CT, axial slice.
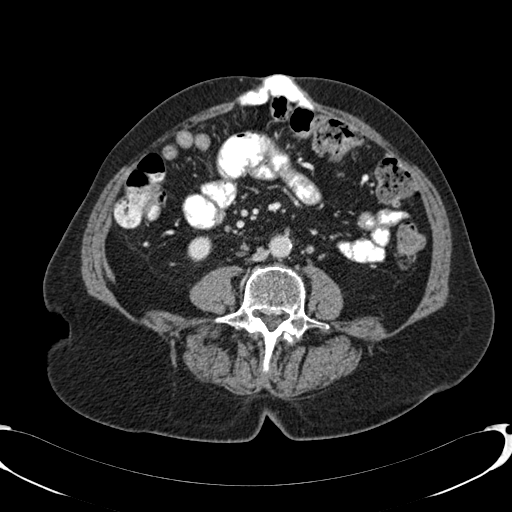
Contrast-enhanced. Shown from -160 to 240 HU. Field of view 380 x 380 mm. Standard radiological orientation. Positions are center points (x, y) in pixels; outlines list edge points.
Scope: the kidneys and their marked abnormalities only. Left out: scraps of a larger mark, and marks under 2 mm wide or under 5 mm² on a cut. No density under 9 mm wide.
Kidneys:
Right kidney tissue: outline (205, 237) (211, 240) (210, 244) (211, 245) (211, 251) (206, 257) (204, 257) (200, 260) (196, 260) (190, 255) (189, 246) (197, 238) (204, 238); the slice crosses its lower third. The left kidney is not seen on this cut.
No focal abnormality is marked in the right kidney on this image.